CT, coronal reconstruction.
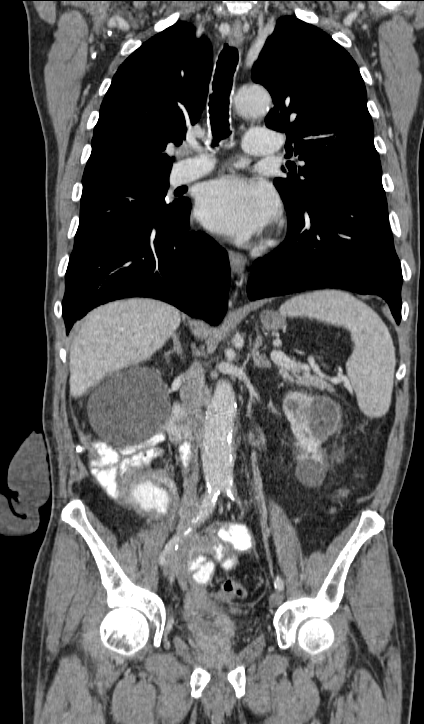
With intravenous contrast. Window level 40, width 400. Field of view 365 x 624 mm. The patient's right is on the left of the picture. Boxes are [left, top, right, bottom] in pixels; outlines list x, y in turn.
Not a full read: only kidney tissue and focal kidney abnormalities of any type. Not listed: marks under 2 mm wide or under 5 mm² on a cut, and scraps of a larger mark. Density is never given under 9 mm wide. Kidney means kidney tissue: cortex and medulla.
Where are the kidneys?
No right kidney tissue is outlined on this cut, only the focal abnormality. Left kidney tissue: outline [291, 392, 304, 392, 308, 395, 312, 395, 315, 397, 311, 404, 309, 414, 309, 427, 316, 440, 324, 441, 322, 447, 322, 452, 327, 456, 330, 456, 330, 460, 320, 463, 314, 458, 312, 458, 312, 453, 310, 453, 308, 455, 309, 458, 306, 458, 301, 462, 298, 461, 295, 446, 293, 444, 293, 435, 290, 428, 291, 424, 289, 423, 287, 417, 284, 414, 282, 404, 282, 398, 286, 394, 289, 394].
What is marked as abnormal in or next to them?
The right kidney has a focal abnormality of 77 x 70 mm, outline [132, 367, 145, 367, 148, 369, 152, 369, 160, 375, 161, 380, 164, 383, 166, 391, 169, 395, 170, 414, 169, 418, 159, 432, 152, 439, 138, 446, 126, 448, 123, 451, 115, 451, 114, 448, 99, 440, 99, 436, 95, 432, 88, 420, 88, 399, 92, 390, 106, 381, 107, 378, 120, 371, 126, 371]; about 15 HU inside, close to water in density.
Focal abnormality of the left kidney, at [284, 400, 301, 410]; only its edge is cut here.
The left kidney has a focal abnormality of 47 x 27 mm, lower third, outline [343, 449, 345, 450, 345, 460, 343, 463, 334, 462, 328, 466, 325, 481, 323, 484, 317, 488, 310, 488, 308, 486, 301, 484, 296, 475, 295, 467, 298, 464, 297, 462, 304, 458, 316, 458, 321, 463, 322, 463, 325, 460, 330, 460, 338, 451]; about 20 HU inside, hypodense to the adjacent parenchyma (70 HU).
Focal abnormality of the left kidney, at [306, 452, 315, 457].
Focal abnormality of the left kidney, lateral part, 40 x 30 mm, outline [318, 395, 329, 397, 335, 401, 340, 406, 339, 408, 342, 414, 338, 419, 336, 431, 327, 439, 327, 441, 316, 441, 311, 434, 309, 428, 308, 418, 311, 402]; average density 20 HU, hypodense to the adjacent parenchyma (90 HU).